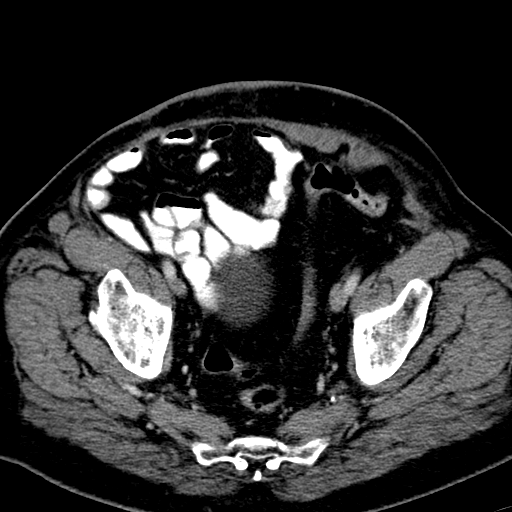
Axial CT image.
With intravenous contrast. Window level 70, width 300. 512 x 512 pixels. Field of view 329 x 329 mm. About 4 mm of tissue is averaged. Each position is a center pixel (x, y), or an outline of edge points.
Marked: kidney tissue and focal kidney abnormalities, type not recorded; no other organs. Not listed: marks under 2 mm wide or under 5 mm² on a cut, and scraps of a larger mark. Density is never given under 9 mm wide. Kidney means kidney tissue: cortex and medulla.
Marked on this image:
The slice lies below the level of the kidneys, by about 12 cm; no kidney tissue is cut.